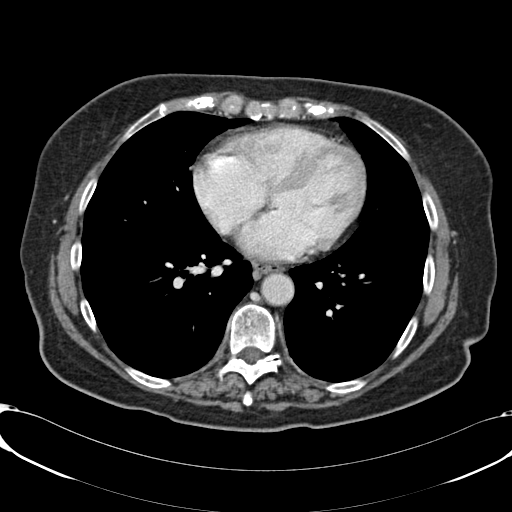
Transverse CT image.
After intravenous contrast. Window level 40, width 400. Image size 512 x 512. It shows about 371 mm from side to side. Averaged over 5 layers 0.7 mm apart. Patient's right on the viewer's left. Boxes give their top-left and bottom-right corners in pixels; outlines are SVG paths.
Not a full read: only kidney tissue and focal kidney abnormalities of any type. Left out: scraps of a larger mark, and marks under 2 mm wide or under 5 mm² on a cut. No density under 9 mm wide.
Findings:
The slice lies above the level of the kidneys, by about 7 cm; no kidney tissue is cut.